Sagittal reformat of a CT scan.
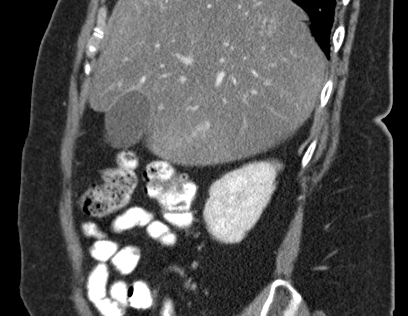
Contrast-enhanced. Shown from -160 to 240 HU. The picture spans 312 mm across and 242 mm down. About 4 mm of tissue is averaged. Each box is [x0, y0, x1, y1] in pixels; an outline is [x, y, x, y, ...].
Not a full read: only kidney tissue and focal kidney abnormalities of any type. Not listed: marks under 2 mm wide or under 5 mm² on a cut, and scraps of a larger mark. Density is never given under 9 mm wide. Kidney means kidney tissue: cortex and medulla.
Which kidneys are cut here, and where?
Right kidney tissue: outline [260, 162, 276, 163, 278, 165, 273, 189, 259, 218, 240, 240, 235, 242, 223, 242, 217, 240, 209, 231, 208, 225, 204, 217, 204, 209, 209, 198, 211, 187, 214, 182, 223, 175, 249, 164].
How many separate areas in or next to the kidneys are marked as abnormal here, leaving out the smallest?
None.
No focal abnormality is marked in the right kidney on this image.